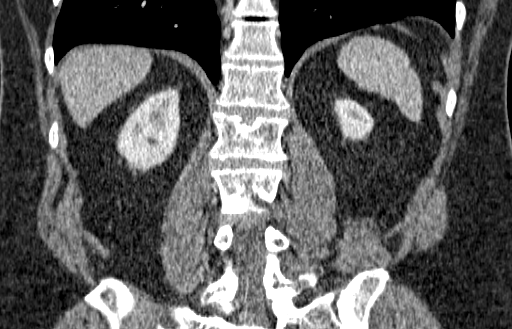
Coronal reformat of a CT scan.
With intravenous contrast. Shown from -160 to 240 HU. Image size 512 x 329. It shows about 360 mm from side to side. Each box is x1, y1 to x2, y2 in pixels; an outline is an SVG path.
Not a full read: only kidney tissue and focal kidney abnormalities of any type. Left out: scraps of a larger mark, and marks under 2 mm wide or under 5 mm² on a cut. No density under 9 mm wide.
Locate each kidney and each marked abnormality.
The right renal parenchyma is at x1=116 y1=86 x2=181 y2=173. Left kidney tissue: x1=334 y1=96 x2=375 y2=141.
| Finding and side | Description | Size on this cut | Attenuation | Position |
|---|---|---|---|---|
| abnormality, right kidney | - | 8 x 6 mm | - | x1=145 y1=136 x2=159 y2=146 |
No abnormality is recorded in the left kidney on this cut.